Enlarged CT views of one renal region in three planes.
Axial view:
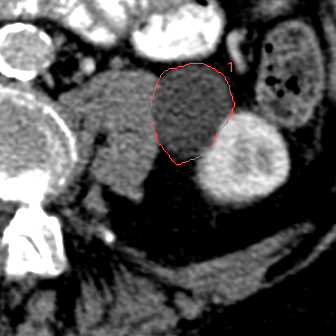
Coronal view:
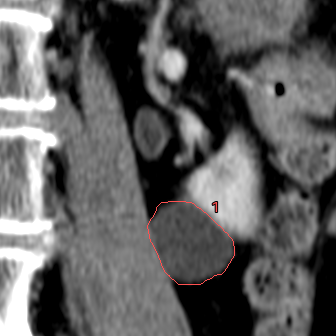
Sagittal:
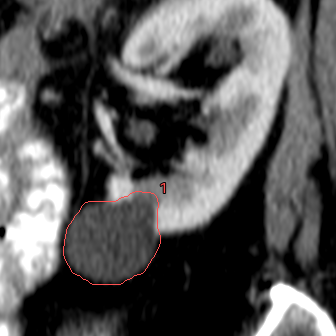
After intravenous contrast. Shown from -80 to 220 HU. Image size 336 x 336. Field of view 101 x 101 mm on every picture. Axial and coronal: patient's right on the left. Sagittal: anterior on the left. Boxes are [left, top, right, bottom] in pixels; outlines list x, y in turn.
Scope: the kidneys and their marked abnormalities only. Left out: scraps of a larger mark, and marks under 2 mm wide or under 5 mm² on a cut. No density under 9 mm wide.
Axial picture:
Left kidney tissue: outline [232, 109, 250, 114, 265, 129, 270, 124, 277, 134, 281, 134, 282, 142, 286, 146, 288, 152, 288, 178, 277, 182, 274, 189, 270, 187, 267, 195, 265, 181, 255, 187, 250, 187, 237, 196, 216, 194, 204, 186, 193, 169, 191, 159, 202, 154, 211, 145, 215, 133, 226, 122], at the level of its lower third.
1. Abnormality of the left kidney, anteromedial part, 30 x 24 mm, mean about 5 HU, near water density.
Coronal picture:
Left kidney tissue: outline [231, 140, 242, 140, 254, 151, 261, 176, 262, 216, 256, 226, 254, 235, 238, 240, 230, 239, 205, 215, 191, 205, 177, 202, 182, 186, 192, 176, 193, 171, 200, 168, 205, 160, 218, 152].
1. The left kidney has an abnormality of 28 x 21 mm, medial lower third.
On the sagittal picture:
Left kidney tissue: outline [173, 0, 268, 0, 286, 18, 289, 40, 286, 80, 272, 124, 262, 147, 247, 169, 244, 177, 234, 188, 224, 205, 203, 223, 187, 232, 175, 235, 160, 235, 155, 227, 156, 201, 152, 195, 133, 194, 129, 198, 122, 199, 114, 204, 106, 204, 102, 201, 108, 180, 113, 178, 147, 179, 165, 177, 184, 157, 188, 149, 203, 144, 206, 140, 207, 119, 209, 116, 207, 101, 227, 74, 226, 70, 217, 59, 210, 56, 204, 58, 168, 57, 155, 65, 143, 69, 137, 69, 124, 62, 126, 44, 141, 19, 154, 8, 166, 5].
1. The left kidney has an abnormality of 34 x 27 mm, anterior lower third.
Axial [149, 63, 235, 165], coronal [147, 201, 235, 285] and sagittal [63, 191, 161, 285] show the same abnormality: left kidney, anteromedial lower third, transverse 25 mm, AP 30 mm, craniocaudal 27 mm.